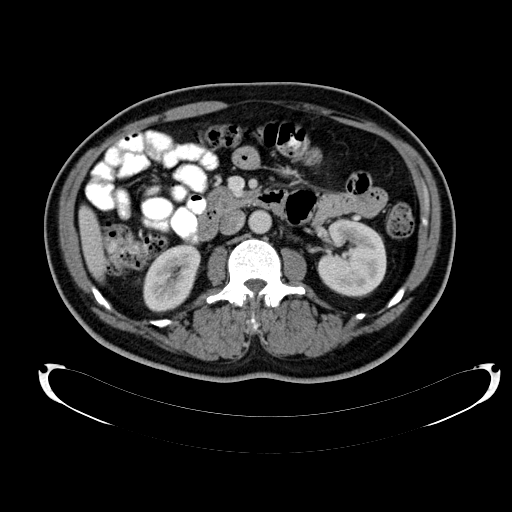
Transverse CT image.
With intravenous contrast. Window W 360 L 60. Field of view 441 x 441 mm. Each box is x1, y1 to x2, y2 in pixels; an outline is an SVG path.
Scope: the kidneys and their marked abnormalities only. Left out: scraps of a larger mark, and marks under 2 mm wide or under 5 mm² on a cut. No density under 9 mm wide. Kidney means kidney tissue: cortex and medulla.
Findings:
Right kidney tissue: outline M181 245L195 248L199 252L201 257L200 265L197 268L192 289L190 290L185 300L179 305H177L175 308L165 311L152 310L146 304L144 298V283L147 272L149 271L153 262L161 253L169 250L170 248Z. Left kidney tissue: outline M341 220L365 224L376 231L382 238L385 252L387 254V269L385 271L382 282L367 295L348 296L337 293L335 290L327 286L319 275L318 262L320 258L324 255L330 254L334 255L335 257L337 255L338 257H342L346 260L348 258L346 252L353 245L348 241H345L344 243L341 241H334L330 236V226L334 222Z, at the level of its middle third.
No focal abnormality is marked in either kidney on this image.